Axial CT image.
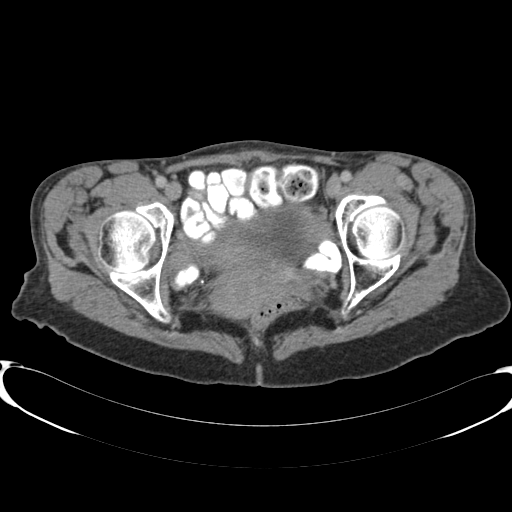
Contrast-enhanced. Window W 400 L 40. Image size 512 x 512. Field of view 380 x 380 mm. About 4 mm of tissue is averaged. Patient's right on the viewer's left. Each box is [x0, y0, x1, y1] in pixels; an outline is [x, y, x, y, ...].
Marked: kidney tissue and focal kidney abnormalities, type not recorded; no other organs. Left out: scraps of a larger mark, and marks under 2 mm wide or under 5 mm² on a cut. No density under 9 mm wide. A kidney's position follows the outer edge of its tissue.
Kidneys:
This slice is about 14 cm below the level of the kidneys and shows no kidney.